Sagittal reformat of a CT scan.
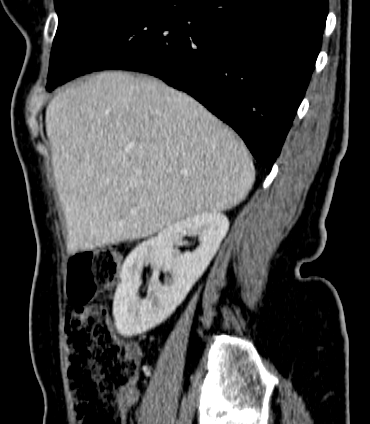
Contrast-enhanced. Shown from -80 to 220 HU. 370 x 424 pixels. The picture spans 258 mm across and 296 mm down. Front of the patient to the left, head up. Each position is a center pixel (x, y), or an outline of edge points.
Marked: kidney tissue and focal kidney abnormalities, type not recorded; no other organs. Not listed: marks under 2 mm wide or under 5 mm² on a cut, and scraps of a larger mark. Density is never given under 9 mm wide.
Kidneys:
Right kidney tissue: outline (202, 211) (215, 211) (219, 215) (223, 215) (229, 220) (229, 228) (225, 237) (218, 247) (213, 258) (208, 264) (208, 267) (202, 273) (202, 275) (195, 281) (195, 283) (190, 289) (190, 292) (187, 294) (187, 296) (180, 305) (172, 311) (170, 316) (156, 327) (153, 327) (148, 331) (144, 331) (142, 333) (136, 333) (131, 336) (118, 331) (114, 316) (114, 299) (116, 289) (119, 283) (119, 270) (126, 256) (142, 241) (145, 241) (151, 237) (155, 237) (159, 232) (170, 224) (173, 224) (182, 219) (186, 219) (191, 215) (196, 215).
The right kidney shows no marked focal abnormality here.